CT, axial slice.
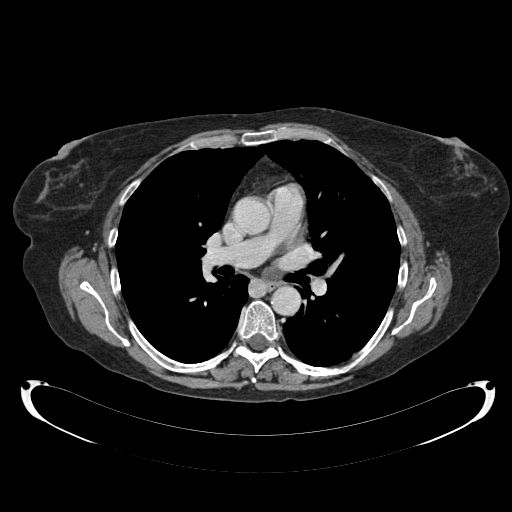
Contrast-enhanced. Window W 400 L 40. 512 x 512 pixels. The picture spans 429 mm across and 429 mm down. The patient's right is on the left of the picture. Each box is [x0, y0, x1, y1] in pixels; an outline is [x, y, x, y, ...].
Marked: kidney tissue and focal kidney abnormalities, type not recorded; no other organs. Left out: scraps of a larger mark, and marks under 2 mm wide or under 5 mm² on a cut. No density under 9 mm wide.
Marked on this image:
The slice lies above the level of the kidney, by roughly 13 cm; no kidney tissue is cut.